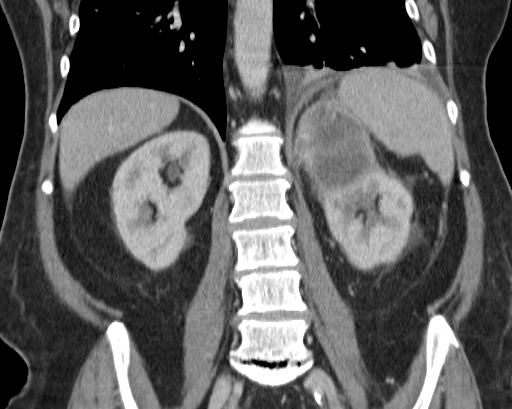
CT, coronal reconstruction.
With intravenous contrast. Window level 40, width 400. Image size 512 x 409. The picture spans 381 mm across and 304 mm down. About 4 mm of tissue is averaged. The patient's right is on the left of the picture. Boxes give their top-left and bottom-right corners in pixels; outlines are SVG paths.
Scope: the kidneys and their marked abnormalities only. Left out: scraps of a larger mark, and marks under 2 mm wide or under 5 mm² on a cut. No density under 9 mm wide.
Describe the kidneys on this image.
Right kidney tissue: x1=110 y1=127 x2=211 y2=273. Left kidney tissue: outline M368 169H383L387 175L393 179L398 180L410 193L414 204V211L411 221L409 241L398 259L390 264L377 266L372 270H361L349 261L344 251L333 237L329 229L322 200L329 192L340 189L350 184L360 175H362L365 170Z.
| Finding | Site and notes | Size | Density | Location |
|---|---|---|---|---|
| mass next to the left kidney | more likely adrenal than renal | 70 x 53 mm | average density 40 HU, darker than the nearby kidney tissue (about 90 HU) | outline M325 96L335 97L340 101H345L350 106L357 115L373 152L369 163L360 175L347 186L339 190H328L318 186L315 183L298 133V128L304 114L314 103Z |